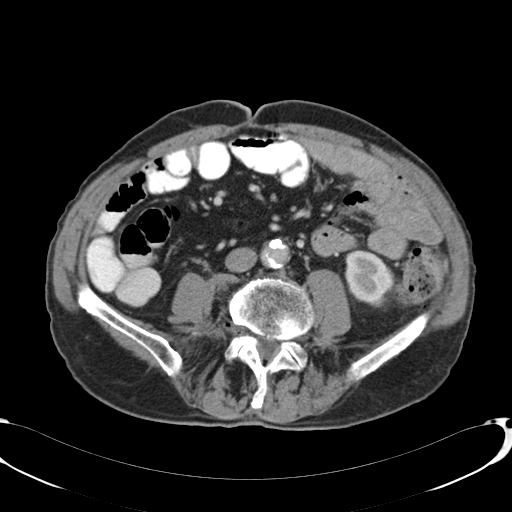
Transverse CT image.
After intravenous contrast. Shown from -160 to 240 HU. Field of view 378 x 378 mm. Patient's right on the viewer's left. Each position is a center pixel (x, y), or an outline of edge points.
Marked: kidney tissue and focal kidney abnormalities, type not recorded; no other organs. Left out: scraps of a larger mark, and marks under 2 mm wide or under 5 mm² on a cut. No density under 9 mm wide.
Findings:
No right kidney on this image. Left kidney tissue: outline (355, 251) (372, 253) (373, 255) (379, 257) (386, 265) (391, 275) (393, 276) (393, 284) (391, 285) (390, 290) (383, 298) (381, 305) (371, 305) (370, 303) (360, 301) (349, 290) (347, 276) (345, 275) (345, 272) (347, 271) (347, 256) (349, 253), at the level of its lower third.